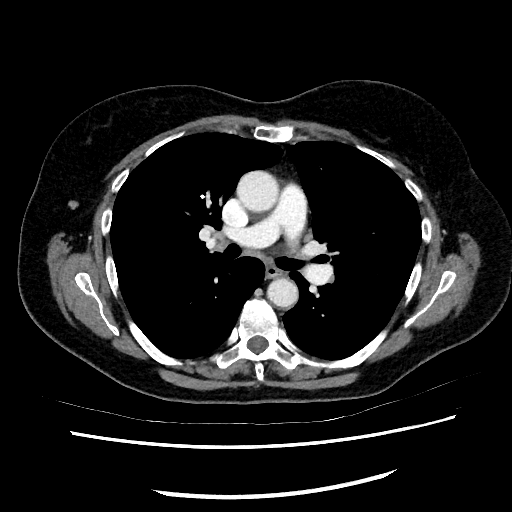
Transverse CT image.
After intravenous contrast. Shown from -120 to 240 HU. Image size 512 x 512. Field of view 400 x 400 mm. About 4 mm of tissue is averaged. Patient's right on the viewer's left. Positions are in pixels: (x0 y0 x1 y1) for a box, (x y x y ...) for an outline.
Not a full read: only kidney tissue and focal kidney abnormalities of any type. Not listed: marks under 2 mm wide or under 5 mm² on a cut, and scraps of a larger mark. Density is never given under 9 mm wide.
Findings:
No kidney is on this slice, which lies roughly 13 cm above the level of the kidneys.